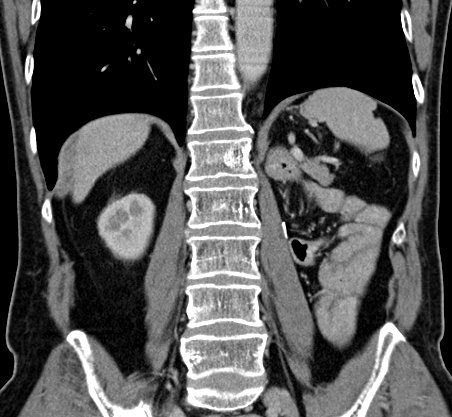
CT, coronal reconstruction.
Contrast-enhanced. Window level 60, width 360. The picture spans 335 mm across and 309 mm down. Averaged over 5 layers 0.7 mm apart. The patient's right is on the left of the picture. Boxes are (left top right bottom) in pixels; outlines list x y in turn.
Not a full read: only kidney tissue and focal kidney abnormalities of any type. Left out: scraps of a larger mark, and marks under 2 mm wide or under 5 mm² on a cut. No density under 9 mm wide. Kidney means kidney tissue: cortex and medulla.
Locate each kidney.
The right renal parenchyma is at (96 191 156 262). No left kidney on this image.
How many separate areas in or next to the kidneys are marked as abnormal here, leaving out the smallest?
None.
No focal abnormality is marked in the right kidney on this image.